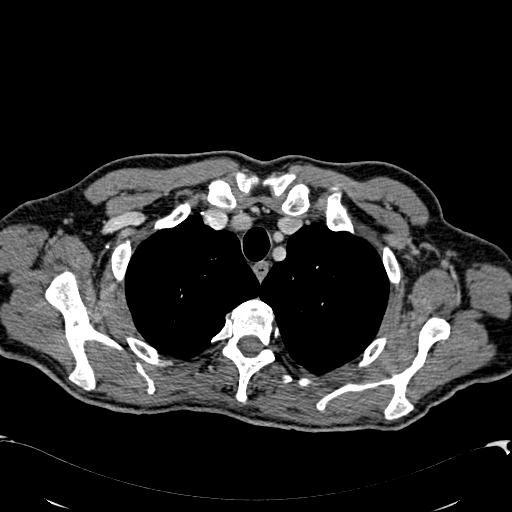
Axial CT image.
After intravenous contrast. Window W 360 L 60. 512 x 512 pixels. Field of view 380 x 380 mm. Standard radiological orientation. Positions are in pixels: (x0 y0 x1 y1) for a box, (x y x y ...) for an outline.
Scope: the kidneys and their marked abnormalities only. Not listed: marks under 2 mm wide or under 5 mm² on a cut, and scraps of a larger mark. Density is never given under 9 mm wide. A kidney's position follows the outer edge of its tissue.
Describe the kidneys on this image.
This slice is roughly 22 cm above the level of the kidneys and shows no kidney.